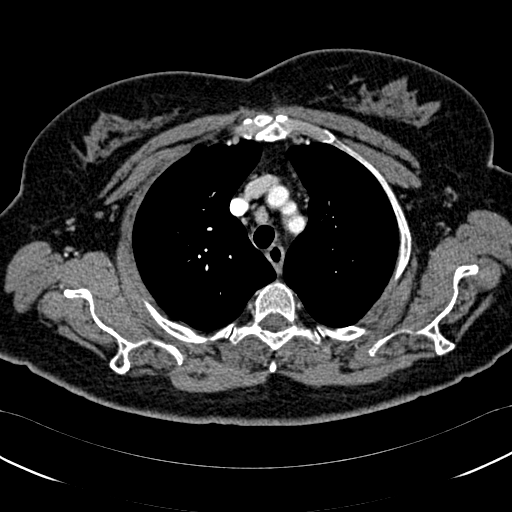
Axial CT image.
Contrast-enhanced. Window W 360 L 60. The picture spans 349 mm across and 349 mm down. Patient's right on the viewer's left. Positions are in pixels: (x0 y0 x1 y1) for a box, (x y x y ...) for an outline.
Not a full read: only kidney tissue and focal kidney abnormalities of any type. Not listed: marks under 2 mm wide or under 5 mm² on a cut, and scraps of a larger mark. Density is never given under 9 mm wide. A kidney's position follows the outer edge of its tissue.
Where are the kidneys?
No kidney is on this slice, which lies about 17 cm above the level of the kidneys.
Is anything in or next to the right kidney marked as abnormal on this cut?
No.
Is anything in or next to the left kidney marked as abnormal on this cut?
No.